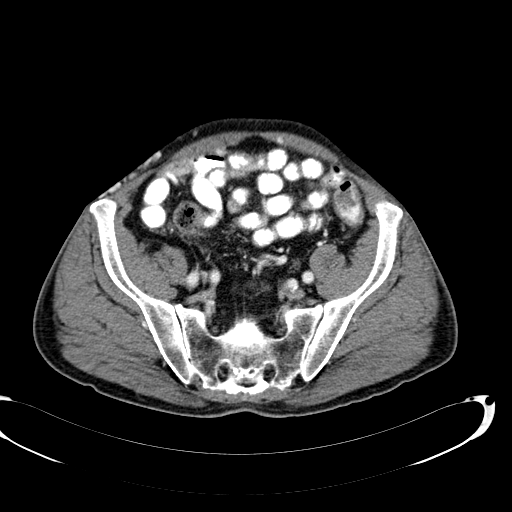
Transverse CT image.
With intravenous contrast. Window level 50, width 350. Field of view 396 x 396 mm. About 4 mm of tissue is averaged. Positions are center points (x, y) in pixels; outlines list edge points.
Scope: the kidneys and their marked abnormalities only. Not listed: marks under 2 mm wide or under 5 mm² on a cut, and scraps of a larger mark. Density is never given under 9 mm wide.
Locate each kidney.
This slice is about 8 cm below the level of the kidney and shows no kidney.
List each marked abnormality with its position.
None.